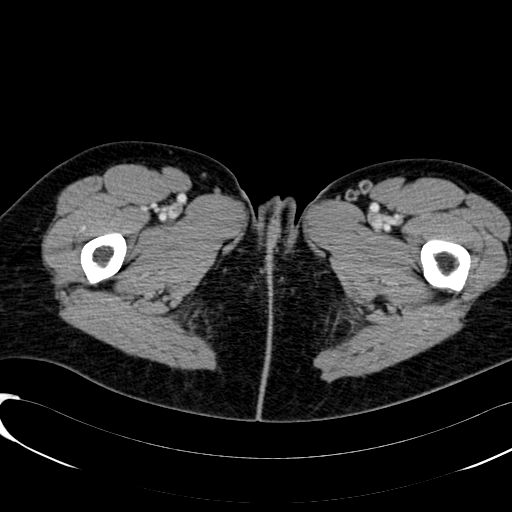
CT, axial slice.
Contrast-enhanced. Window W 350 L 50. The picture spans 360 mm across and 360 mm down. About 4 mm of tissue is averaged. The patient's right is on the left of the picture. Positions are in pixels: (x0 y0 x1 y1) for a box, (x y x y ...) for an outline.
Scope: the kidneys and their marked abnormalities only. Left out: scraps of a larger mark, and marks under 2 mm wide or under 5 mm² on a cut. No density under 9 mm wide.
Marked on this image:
This slice is roughly 24 cm below the level of the kidneys and shows no kidney.